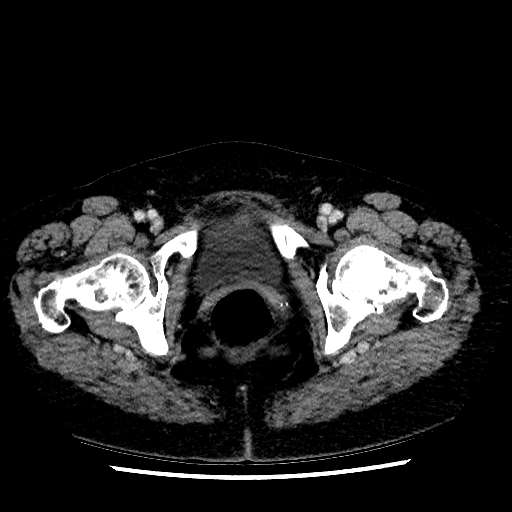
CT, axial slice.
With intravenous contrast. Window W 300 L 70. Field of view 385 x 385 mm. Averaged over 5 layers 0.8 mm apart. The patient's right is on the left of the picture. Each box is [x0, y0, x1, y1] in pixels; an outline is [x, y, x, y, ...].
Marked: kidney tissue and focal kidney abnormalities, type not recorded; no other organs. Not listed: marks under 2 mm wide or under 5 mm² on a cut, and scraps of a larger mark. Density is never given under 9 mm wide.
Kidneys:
The slice lies below the level of the kidneys, by about 19 cm; no kidney tissue is cut.